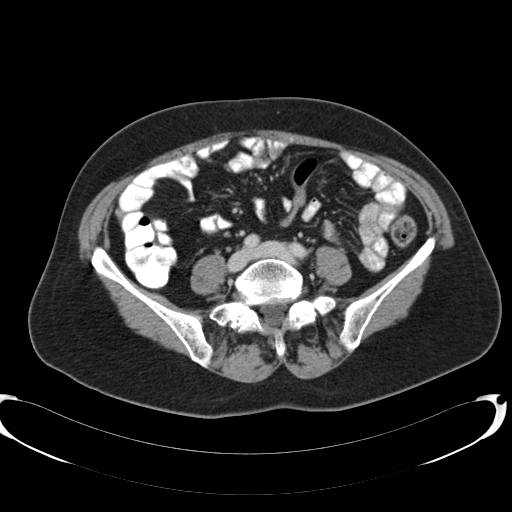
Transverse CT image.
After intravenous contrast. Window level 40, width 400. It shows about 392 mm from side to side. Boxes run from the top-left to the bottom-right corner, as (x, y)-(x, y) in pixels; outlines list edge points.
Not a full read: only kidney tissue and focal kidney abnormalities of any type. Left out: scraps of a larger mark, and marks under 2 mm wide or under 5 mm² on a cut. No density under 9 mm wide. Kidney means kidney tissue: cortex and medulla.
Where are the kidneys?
The slice lies below the level of the kidneys, by roughly 3 cm; no kidney tissue is cut.
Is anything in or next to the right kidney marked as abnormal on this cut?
No.
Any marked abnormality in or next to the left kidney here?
No.